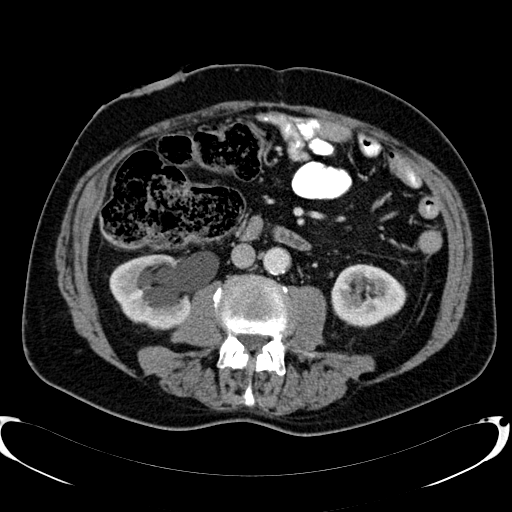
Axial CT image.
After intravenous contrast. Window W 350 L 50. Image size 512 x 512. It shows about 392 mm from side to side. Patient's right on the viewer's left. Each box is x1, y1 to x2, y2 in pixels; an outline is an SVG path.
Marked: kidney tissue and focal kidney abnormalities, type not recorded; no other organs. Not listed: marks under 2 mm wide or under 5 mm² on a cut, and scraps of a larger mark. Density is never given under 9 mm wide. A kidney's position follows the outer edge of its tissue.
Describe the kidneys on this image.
The right renal parenchyma is at x1=109 y1=253 x2=193 y2=331, cut through its interpolar region. Left kidney x1=330 y1=262 x2=408 y2=329.
No focal abnormality is marked in either kidney on this image.